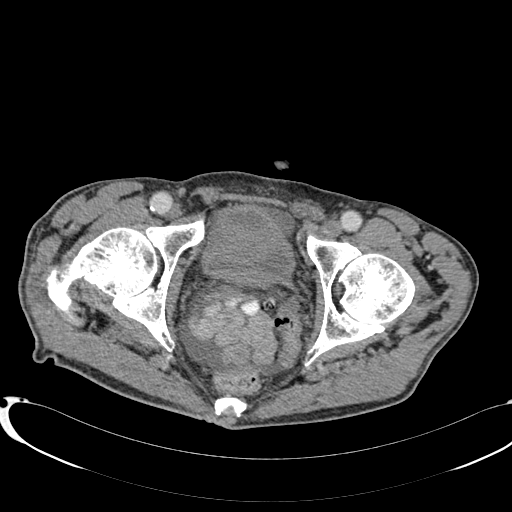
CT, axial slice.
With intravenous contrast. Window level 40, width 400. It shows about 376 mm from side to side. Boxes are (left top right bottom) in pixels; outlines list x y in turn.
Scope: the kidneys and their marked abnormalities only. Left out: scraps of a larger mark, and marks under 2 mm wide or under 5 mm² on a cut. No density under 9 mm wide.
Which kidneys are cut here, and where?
No kidney is on this slice, which lies roughly 19 cm below the level of the kidneys.
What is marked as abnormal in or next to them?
None.